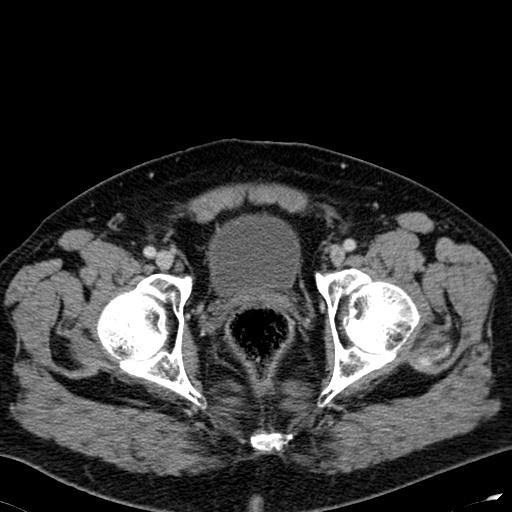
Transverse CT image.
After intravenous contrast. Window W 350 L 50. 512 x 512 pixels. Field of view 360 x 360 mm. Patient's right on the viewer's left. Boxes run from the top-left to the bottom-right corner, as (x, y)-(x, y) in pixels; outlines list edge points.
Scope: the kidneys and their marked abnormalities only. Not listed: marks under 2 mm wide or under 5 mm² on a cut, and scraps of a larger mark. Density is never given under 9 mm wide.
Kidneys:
The slice lies below the level of the kidneys, by roughly 18 cm; no kidney tissue is cut.